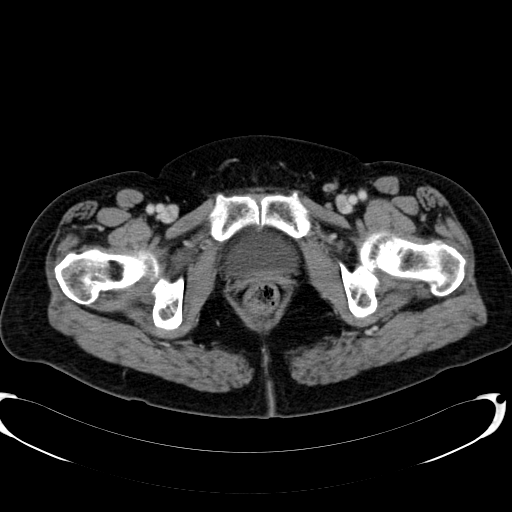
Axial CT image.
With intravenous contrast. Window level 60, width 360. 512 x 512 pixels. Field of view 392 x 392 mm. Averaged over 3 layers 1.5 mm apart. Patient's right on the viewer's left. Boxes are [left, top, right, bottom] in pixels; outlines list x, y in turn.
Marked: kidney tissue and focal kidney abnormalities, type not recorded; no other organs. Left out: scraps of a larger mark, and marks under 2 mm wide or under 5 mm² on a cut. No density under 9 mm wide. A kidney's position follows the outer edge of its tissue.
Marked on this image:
No kidney is on this slice, which lies about 18 cm below the level of the kidneys.